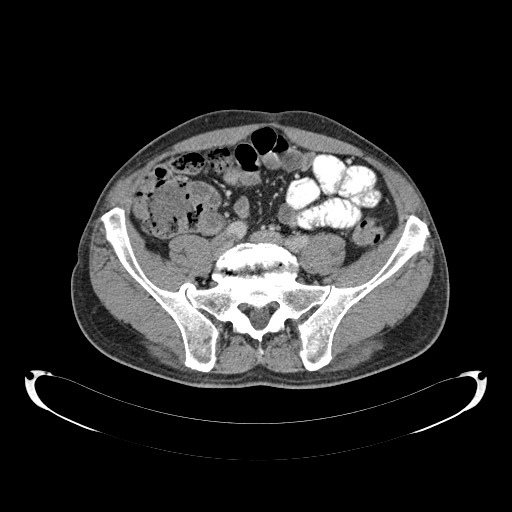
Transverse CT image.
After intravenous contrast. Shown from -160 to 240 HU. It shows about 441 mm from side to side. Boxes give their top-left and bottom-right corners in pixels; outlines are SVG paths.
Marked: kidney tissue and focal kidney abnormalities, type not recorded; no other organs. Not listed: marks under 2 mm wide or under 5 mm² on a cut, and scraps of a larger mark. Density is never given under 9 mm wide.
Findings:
This slice is about 5 cm below the level of the kidneys and shows no kidney.